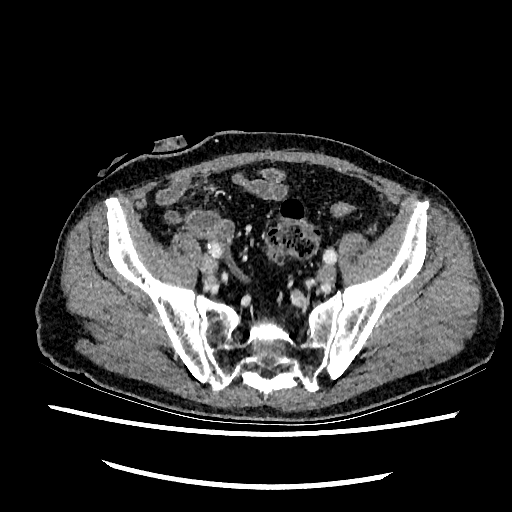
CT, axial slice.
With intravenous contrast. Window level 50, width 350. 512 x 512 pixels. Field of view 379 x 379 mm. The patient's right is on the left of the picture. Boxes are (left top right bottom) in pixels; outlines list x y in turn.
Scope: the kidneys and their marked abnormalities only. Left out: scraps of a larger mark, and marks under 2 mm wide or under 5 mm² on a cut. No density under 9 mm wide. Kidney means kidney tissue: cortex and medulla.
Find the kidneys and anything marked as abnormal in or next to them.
The slice lies below the level of the kidneys, by about 11 cm; no kidney tissue is cut.